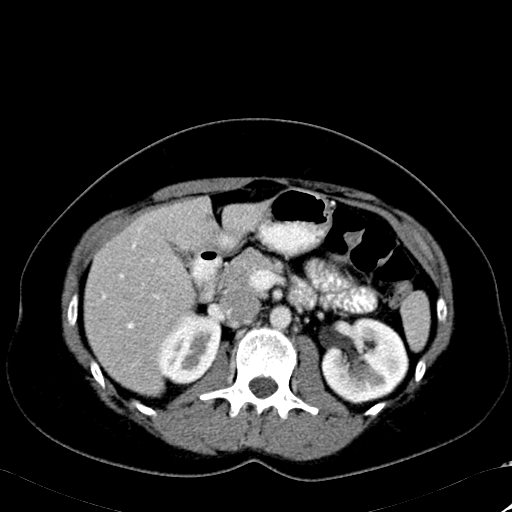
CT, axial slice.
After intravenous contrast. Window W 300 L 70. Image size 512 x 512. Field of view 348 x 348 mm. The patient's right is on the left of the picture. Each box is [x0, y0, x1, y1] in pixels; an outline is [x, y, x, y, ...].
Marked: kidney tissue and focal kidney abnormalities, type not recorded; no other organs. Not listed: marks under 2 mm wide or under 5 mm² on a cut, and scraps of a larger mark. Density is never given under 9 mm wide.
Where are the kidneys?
Right kidney tissue: outline [192, 317, 213, 319, 219, 324, 221, 328, 219, 347, 214, 360, 199, 379, 187, 383, 176, 383, 170, 380, 161, 370, 160, 354, 162, 348, 175, 328, 181, 322], at the level of its upper pole. Left kidney tissue: outline [358, 320, 373, 320, 389, 327, 396, 332, 399, 335, 407, 353, 408, 367, 407, 373, 404, 375, 400, 383, 391, 392, 372, 400, 354, 402, 342, 398, 332, 390, 325, 377, 325, 373, 323, 370, 323, 360, 328, 352, 338, 351, 343, 355, 346, 367, 351, 372, 354, 368, 356, 362, 360, 361, 360, 363, 366, 363, 368, 362, 366, 361, 366, 356, 374, 351, 375, 346, 371, 341, 361, 338, 356, 333, 354, 323], cut through its interpolar region.
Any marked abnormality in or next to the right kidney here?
No. The right kidney shows no marked abnormality here.
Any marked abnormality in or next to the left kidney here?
No. No focal abnormality is marked in the left kidney on this image.